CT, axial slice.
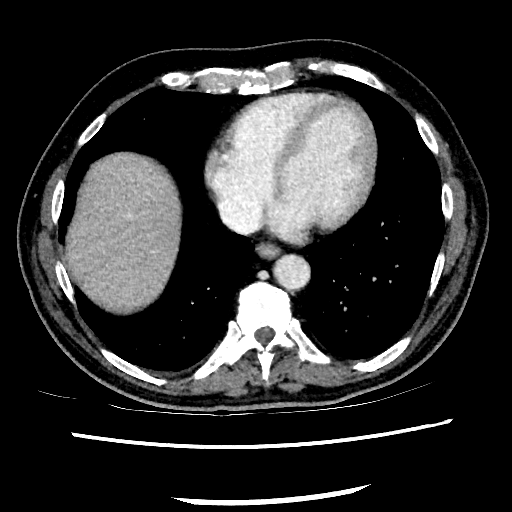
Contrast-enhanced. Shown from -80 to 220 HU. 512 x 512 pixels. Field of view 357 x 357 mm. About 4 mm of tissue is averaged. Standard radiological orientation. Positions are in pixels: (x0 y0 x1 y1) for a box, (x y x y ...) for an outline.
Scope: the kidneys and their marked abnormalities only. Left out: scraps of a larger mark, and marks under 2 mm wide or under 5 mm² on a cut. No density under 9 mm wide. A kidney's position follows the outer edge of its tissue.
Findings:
No kidney is on this slice, which lies roughly 7 cm above the level of the kidneys.